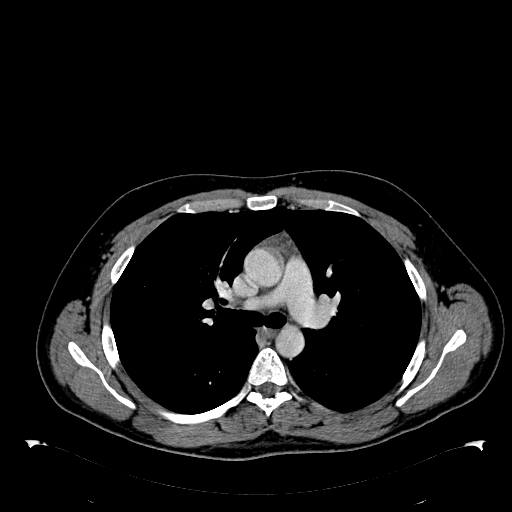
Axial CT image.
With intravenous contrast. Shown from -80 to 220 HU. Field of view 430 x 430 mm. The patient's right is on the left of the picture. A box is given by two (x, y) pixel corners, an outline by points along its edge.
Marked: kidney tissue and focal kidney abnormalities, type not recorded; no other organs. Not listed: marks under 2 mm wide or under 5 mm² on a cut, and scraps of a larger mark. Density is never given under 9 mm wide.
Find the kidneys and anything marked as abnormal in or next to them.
This slice is about 17 cm above the level of the kidneys and shows no kidney.